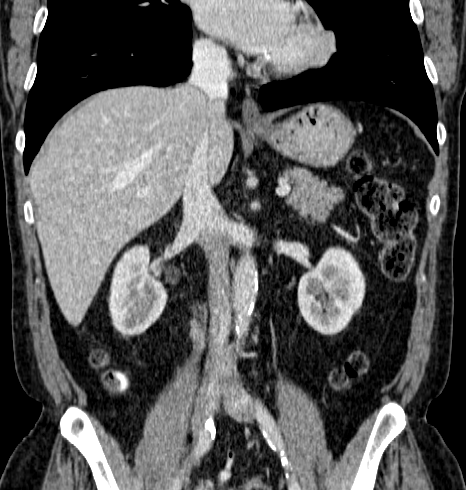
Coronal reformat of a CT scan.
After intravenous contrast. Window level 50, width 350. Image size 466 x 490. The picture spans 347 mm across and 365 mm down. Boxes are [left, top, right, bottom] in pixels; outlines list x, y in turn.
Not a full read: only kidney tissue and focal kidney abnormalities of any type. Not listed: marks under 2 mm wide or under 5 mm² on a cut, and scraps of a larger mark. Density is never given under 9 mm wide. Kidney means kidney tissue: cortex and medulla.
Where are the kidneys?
The right renal parenchyma is at [106, 244, 169, 339]. Left kidney [296, 244, 367, 337].
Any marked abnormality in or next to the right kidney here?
No. The right kidney shows no marked lesion here.
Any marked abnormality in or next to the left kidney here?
No. No lesion is recorded in the left kidney on this cut.